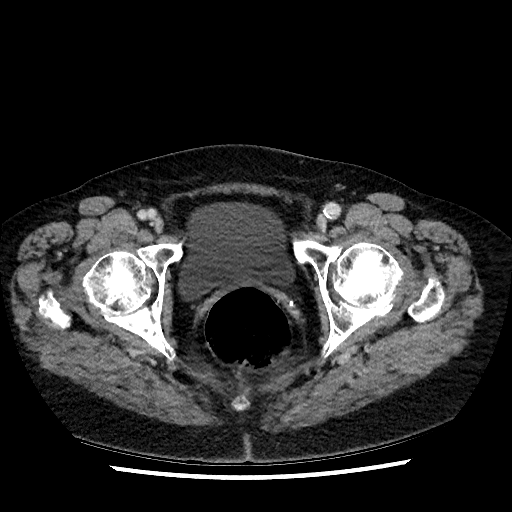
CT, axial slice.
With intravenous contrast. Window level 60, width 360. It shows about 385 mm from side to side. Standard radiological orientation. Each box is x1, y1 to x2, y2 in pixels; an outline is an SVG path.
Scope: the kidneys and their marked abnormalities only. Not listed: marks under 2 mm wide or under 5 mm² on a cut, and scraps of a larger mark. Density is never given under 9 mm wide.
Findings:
The slice lies below the level of the kidneys, by roughly 18 cm; no kidney tissue is cut.